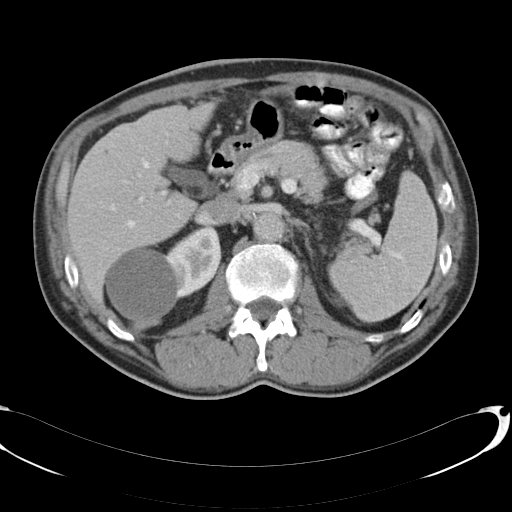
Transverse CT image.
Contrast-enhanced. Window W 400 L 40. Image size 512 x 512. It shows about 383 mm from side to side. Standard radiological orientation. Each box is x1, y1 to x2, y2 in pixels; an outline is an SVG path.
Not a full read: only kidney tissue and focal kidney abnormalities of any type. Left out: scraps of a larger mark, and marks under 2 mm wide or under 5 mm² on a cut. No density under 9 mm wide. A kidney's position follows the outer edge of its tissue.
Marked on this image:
Right kidney tissue: outline M206 227H210L211 229L215 230V232L217 233L219 246L221 247V261L219 262L218 269L215 272L213 278L205 286L200 287L199 289L194 290L191 293L181 296L176 299V291L178 285L177 279L165 257L170 253V250L173 249L183 239L189 237L195 231L205 229Z, at the level of its upper pole. No left kidney on this image.
The right kidney has a focal lesion of 56 x 55 mm, lateral part, outline M142 246H147L149 249L165 255L166 260L173 269L177 278V297L172 307L164 315L155 319L133 320L121 314L114 307L107 293V288L104 285V282L106 273L114 262L127 251Z; about 35 HU inside, darker than the nearby kidney tissue (about 130 HU).